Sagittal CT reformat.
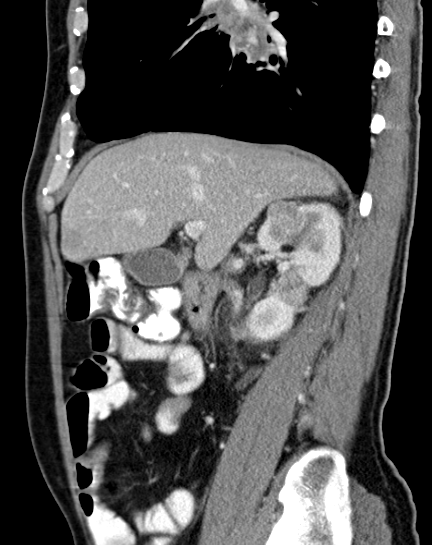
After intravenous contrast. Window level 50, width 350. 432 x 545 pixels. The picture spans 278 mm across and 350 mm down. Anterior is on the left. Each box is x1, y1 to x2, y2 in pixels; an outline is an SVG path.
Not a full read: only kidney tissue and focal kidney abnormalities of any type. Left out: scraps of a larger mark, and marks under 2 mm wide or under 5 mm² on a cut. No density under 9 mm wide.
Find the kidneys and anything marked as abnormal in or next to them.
Right kidney tissue: in two parts, outline M273 287L278 297L291 305L299 307L291 315L290 325L279 339L275 341L260 342L253 338L248 326L256 305L266 297Z and outline M318 203H323L335 209L341 218V246L332 269L331 276L318 285L308 288L302 281L296 278V271L305 268L303 266H292L289 271L280 272V263L286 258H288L294 252L296 247L293 245L284 246L281 248V252L271 254L260 246L258 241V233L261 226L266 222L268 210L276 204H283L278 209L280 211L288 213L291 212L294 209L285 207L284 204L299 205Z.
| Finding | Site and notes | Size | Density | Location |
|---|---|---|---|---|
| focal lesion, right kidney | seen only at its margin on this cut | - | - | x1=259 y1=308 x2=275 y2=326 |
| focal lesion, right kidney | middle third | 26 x 22 mm | about 90 HU inside, hypodense to the adjacent parenchyma (150 HU) | outline M291 266H304L305 268L303 270H298L296 272H297L296 276L303 281L306 284V286L309 288V292L305 295V301L299 306H293L286 303L277 297L274 291V287L277 284V280L279 279L281 273L289 270Z |
| focal lesion, right kidney | seen only at its margin on this cut | - | - | x1=276 y1=205 x2=296 y2=214 |